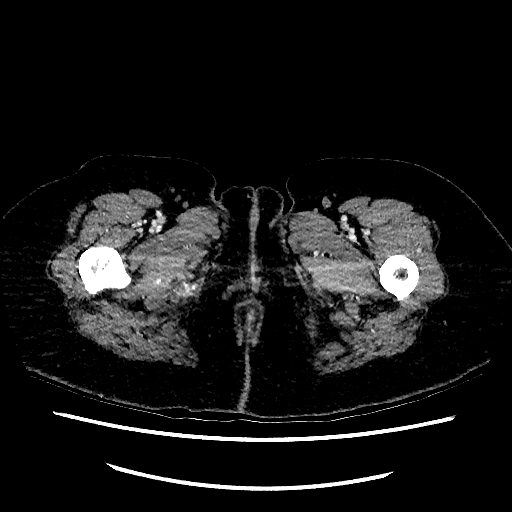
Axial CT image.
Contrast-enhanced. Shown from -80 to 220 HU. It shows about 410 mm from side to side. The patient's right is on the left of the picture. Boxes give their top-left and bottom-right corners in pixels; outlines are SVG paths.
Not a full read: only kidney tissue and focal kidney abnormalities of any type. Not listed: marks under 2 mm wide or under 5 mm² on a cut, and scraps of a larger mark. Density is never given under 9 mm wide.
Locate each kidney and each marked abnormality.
This slice is about 20 cm below the level of the kidneys and shows no kidney.